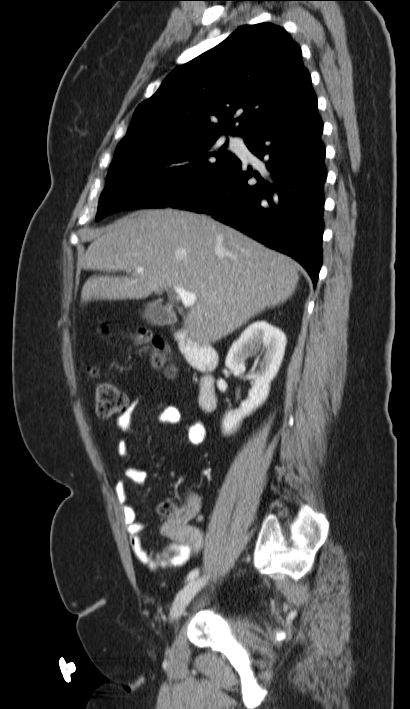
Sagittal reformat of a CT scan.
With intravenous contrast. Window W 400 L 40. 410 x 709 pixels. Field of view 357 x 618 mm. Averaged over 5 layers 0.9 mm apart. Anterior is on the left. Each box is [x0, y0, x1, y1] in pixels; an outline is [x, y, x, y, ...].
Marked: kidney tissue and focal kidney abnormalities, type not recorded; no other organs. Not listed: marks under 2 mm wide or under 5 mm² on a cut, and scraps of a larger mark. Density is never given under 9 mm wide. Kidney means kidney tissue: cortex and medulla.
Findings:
Right kidney [221, 318, 288, 436].